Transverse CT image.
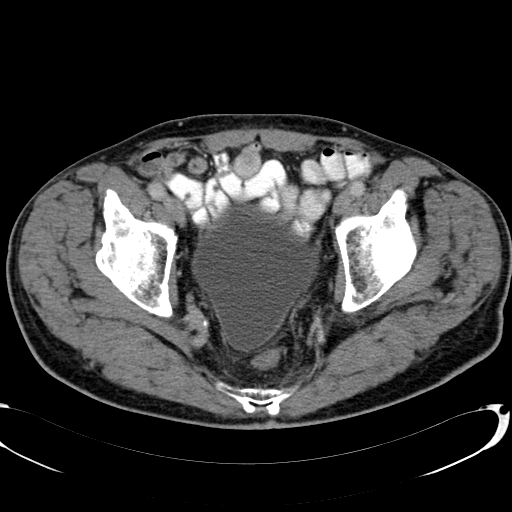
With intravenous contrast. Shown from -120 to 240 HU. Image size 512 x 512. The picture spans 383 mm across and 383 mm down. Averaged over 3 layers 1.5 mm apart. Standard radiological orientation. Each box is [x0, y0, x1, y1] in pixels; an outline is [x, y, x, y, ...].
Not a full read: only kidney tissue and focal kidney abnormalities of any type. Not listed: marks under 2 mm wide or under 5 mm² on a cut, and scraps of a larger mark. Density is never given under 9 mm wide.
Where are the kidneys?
No kidney is on this slice, which lies about 8 cm below the level of the kidneys.
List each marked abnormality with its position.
None.